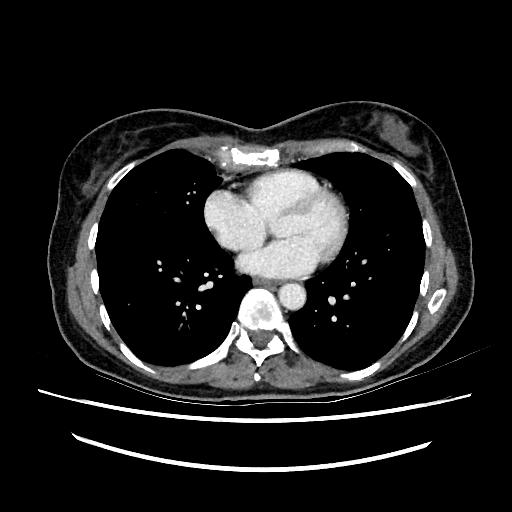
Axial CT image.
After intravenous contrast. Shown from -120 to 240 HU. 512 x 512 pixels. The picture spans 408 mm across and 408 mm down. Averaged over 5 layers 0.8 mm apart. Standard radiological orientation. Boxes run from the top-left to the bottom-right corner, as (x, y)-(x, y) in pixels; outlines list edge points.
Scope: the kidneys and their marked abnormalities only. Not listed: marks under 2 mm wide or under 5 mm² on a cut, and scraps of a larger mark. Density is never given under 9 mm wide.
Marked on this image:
No kidney is on this slice, which lies about 9 cm above the level of the kidneys.